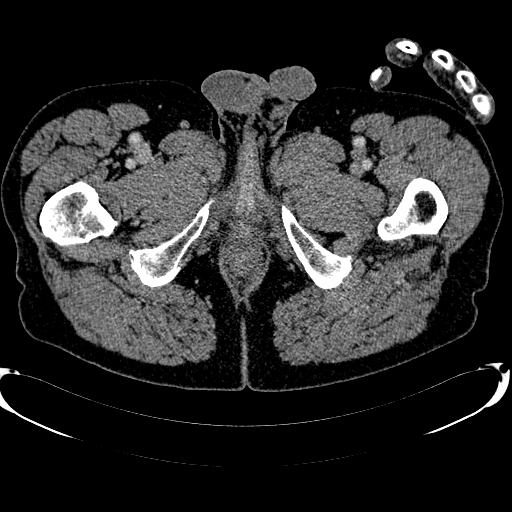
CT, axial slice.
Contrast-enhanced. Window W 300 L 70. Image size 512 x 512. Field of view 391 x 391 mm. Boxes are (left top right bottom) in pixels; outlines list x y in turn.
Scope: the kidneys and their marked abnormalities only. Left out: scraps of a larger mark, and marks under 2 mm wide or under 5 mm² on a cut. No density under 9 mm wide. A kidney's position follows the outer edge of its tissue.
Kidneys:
The slice lies below the level of the kidneys, by about 24 cm; no kidney tissue is cut.